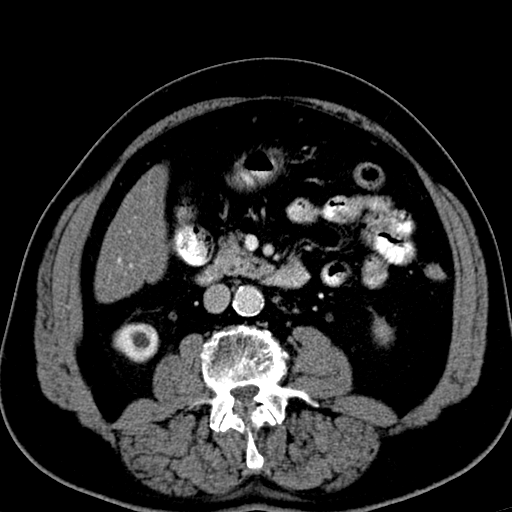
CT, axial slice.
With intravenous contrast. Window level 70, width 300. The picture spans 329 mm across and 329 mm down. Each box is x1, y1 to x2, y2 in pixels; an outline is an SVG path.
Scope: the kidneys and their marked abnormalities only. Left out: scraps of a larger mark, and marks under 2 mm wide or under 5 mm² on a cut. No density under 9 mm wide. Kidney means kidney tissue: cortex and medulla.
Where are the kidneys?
Right kidney tissue: outline M137 325H148L153 327L156 330L159 337L156 352L146 360H134L127 357L118 345V336L120 333L127 327H132Z, at the level of its lower third. Left kidney tissue: x1=372 y1=323 x2=392 y2=345; the slice crosses its lower third.
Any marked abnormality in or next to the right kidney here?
Yes. Lesion of the right kidney, at x1=131 y1=329 x2=153 y2=349; seen only at its margin on this cut.
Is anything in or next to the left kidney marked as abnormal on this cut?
No. No focal abnormality is marked in the left kidney on this image.